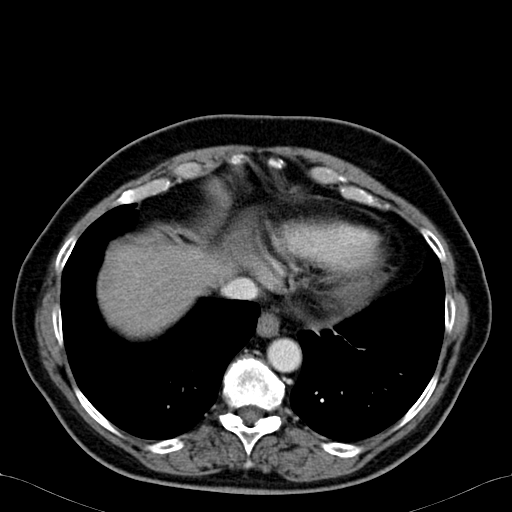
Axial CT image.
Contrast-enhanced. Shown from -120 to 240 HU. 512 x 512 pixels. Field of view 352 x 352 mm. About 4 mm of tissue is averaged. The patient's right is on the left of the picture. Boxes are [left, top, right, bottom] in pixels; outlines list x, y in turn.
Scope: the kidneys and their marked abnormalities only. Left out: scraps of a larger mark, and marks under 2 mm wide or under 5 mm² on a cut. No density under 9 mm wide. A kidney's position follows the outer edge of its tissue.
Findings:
No kidney is on this slice, which lies about 6 cm above the level of the kidney.